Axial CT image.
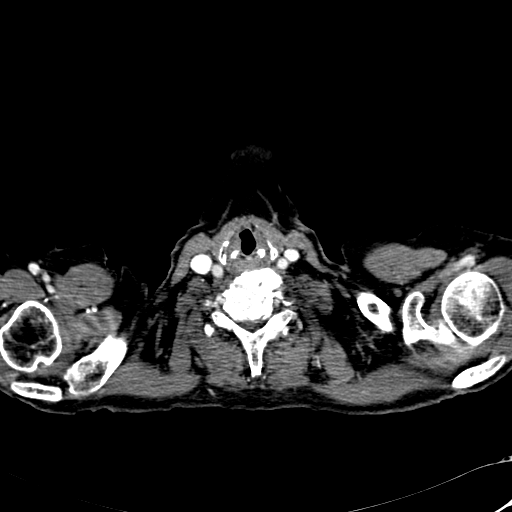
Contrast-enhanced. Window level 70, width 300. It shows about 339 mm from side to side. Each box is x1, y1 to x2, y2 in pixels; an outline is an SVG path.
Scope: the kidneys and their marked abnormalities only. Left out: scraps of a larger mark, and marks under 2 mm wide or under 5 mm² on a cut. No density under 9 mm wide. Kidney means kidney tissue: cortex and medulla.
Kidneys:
No kidney is on this slice, which lies about 29 cm above the level of the kidney.